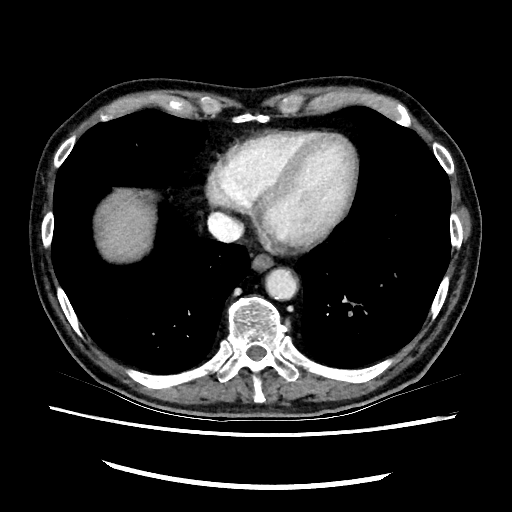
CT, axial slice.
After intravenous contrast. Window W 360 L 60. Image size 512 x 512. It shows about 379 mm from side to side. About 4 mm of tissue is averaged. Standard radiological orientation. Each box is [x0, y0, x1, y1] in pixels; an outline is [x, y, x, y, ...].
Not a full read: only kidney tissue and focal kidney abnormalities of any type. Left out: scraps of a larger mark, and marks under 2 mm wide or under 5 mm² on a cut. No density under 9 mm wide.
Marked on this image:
This slice is roughly 8 cm above the level of the kidneys and shows no kidney.